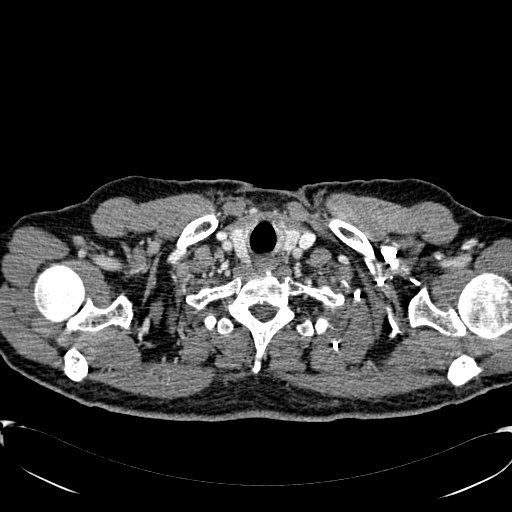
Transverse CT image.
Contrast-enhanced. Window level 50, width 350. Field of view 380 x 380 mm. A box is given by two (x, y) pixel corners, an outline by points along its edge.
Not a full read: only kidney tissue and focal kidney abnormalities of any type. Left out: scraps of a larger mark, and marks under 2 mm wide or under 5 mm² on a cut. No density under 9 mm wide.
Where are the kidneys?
The slice lies above the level of the kidney, by roughly 27 cm; no kidney tissue is cut.
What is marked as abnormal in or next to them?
None.